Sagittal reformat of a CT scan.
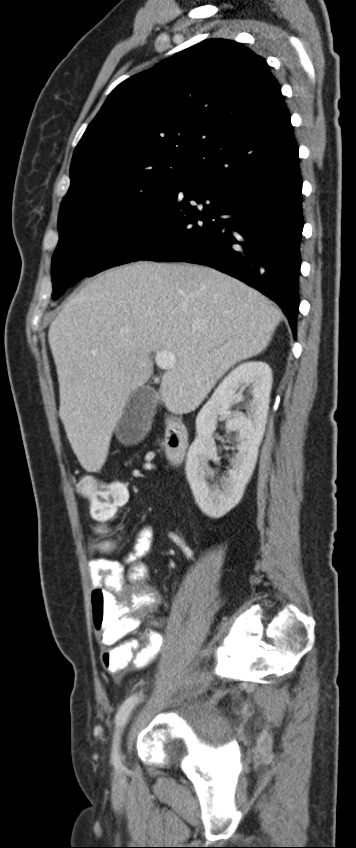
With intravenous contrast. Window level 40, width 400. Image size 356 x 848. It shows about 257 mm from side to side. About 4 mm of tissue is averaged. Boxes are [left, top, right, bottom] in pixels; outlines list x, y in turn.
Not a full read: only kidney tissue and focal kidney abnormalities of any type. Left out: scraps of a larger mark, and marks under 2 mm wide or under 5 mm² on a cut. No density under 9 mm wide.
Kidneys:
Right kidney tissue: [183, 359, 274, 520].